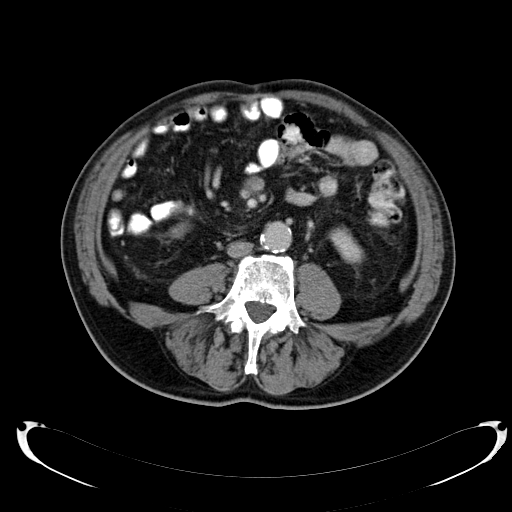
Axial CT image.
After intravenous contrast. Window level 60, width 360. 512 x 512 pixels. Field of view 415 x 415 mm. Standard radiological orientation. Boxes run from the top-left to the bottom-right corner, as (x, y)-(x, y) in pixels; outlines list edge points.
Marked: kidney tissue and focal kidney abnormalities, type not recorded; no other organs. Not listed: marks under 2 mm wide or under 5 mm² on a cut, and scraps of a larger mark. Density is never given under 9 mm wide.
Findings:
Right kidney tissue: (170, 222)-(189, 238). Left kidney (326, 226)-(367, 266), cut through its lower pole.
No focal abnormality is marked in either kidney on this image.